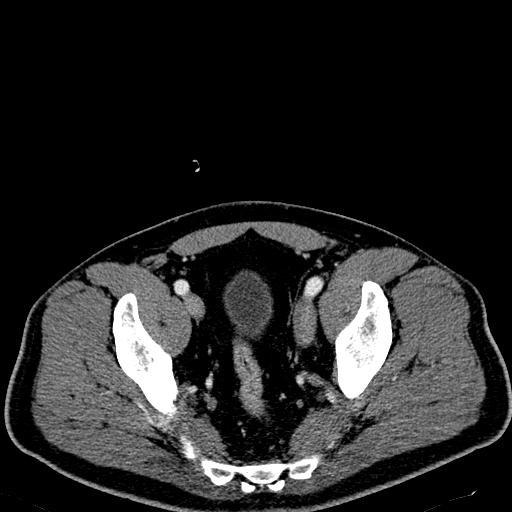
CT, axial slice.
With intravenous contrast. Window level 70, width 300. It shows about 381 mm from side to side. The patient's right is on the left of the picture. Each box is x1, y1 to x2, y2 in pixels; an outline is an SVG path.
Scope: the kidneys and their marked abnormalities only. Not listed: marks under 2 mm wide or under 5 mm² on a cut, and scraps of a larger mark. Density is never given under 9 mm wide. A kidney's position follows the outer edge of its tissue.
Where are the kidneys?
The slice lies below the level of the kidneys, by roughly 15 cm; no kidney tissue is cut.
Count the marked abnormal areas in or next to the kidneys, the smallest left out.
None.